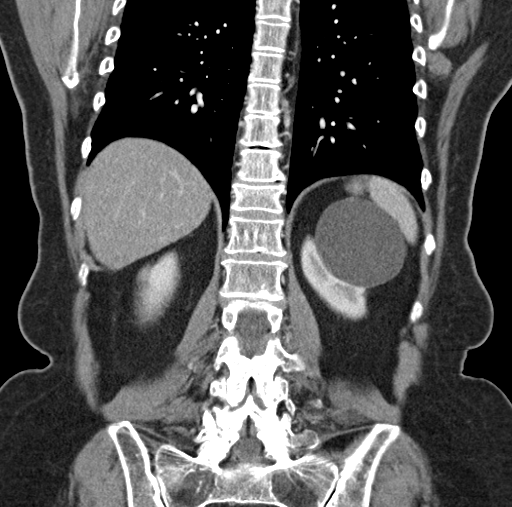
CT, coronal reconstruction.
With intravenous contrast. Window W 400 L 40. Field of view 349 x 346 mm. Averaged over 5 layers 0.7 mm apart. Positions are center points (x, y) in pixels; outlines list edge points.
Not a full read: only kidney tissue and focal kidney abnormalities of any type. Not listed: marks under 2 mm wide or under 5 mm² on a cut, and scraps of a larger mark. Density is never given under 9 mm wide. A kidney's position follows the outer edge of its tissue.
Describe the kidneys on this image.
Right kidney tissue: outline (168, 254) (173, 255) (177, 267) (177, 274) (172, 295) (162, 310) (154, 315) (147, 316) (142, 311) (142, 286) (144, 281) (141, 274) (144, 270) (149, 269). Left kidney tissue: outline (314, 233) (314, 242) (319, 258) (333, 275) (344, 282) (357, 287) (365, 288) (366, 311) (361, 317) (349, 317) (333, 309) (318, 294) (308, 281) (302, 265) (302, 252) (307, 245) (310, 236).
[{"finding": "focal lesion", "kidney": "left", "size": "66 by 56 mm", "density": "mean about 5 HU, close to water in density", "location": "outline (347, 197) (357, 197) (361, 199) (371, 200) (374, 202) (382, 208) (398, 225) (401, 235) (404, 247) (404, 260) (397, 276) (372, 288) (356, 287) (343, 282) (333, 276) (320, 261) (316, 251) (314, 238) (318, 223) (323, 212) (335, 202)"}]
The right kidney shows no marked focal lesion here.